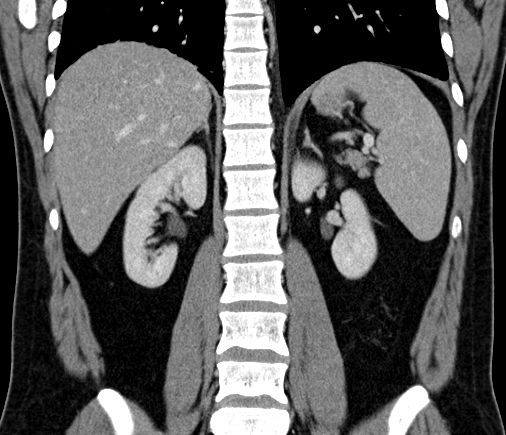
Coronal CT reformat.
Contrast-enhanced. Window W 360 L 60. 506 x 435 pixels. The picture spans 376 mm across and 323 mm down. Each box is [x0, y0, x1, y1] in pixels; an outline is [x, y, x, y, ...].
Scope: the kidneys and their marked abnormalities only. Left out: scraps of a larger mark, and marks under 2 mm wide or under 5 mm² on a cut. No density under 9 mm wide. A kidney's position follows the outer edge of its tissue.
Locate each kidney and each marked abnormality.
Right kidney tissue: outline [190, 146, 195, 146, 202, 150, 206, 158, 206, 198, 202, 205, 197, 208, 192, 207, 187, 202, 186, 189, 184, 185, 181, 182, 178, 181, 165, 201, 159, 207, 156, 213, 152, 235, 146, 245, 147, 258, 150, 261, 151, 260, 155, 255, 159, 254, 164, 247, 171, 245, 175, 245, 177, 247, 178, 255, 174, 268, 166, 282, 157, 288, 147, 288, 131, 279, 125, 268, 123, 240, 127, 216, 134, 197, 141, 184, 169, 158, 179, 151]. Left kidney tissue: in two parts, outline [300, 164, 314, 164, 318, 167, 320, 167, 323, 170, 325, 176, 322, 183, 315, 190, 311, 197, 307, 200, 299, 200, 296, 197, 292, 188, 293, 172, 296, 167] and outline [344, 191, 356, 191, 359, 194, 369, 216, 377, 245, 375, 260, 370, 268, 362, 276, 358, 278, 348, 278, 344, 276, 337, 267, 331, 254, 332, 244, 345, 224, 345, 218, 342, 210, 341, 201, 341, 195].
No lesion is recorded in either kidney on this cut.